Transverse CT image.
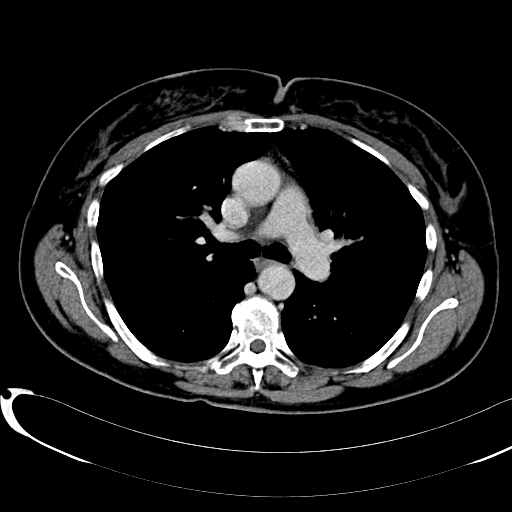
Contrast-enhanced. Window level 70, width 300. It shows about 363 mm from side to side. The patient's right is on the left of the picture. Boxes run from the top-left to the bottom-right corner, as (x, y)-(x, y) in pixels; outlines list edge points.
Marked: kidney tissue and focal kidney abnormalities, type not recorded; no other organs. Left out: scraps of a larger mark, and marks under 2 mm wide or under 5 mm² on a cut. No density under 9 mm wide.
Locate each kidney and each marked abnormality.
This slice is roughly 15 cm above the level of the kidneys and shows no kidney.